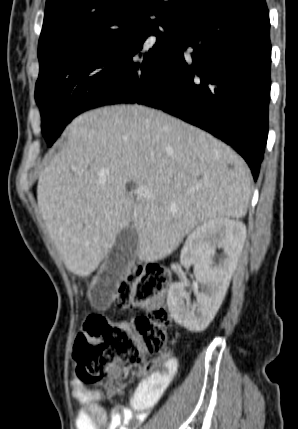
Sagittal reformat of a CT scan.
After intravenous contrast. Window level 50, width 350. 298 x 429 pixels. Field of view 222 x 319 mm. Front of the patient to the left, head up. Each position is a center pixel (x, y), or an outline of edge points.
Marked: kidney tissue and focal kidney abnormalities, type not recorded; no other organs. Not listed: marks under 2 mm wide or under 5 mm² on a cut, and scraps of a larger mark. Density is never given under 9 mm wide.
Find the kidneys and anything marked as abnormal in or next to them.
Right kidney tissue: outline (215, 218) (233, 218) (235, 220) (243, 222) (245, 224) (247, 232) (246, 240) (239, 259) (238, 266) (226, 291) (224, 300) (218, 312) (208, 327) (200, 333) (192, 333) (175, 322) (169, 310) (167, 302) (168, 292) (171, 284) (178, 280) (182, 280) (184, 284) (184, 289) (188, 294) (185, 301) (186, 303) (189, 306) (195, 305) (193, 301) (196, 297) (197, 290) (199, 287) (197, 277) (194, 268) (190, 265) (184, 266) (179, 257) (187, 241) (186, 240) (193, 230) (201, 224) (205, 224) (209, 220) (213, 220).
No focal lesion is recorded in the right kidney on this cut.